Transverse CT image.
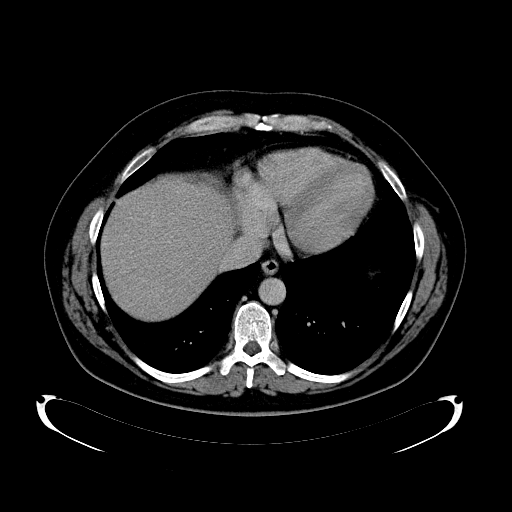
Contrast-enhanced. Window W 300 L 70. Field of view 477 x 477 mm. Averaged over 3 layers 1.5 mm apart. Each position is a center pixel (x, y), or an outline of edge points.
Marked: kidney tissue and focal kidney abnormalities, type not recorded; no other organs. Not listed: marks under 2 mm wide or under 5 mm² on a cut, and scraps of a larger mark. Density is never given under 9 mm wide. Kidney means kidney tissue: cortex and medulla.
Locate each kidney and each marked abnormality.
This slice is roughly 8 cm above the level of the kidneys and shows no kidney.